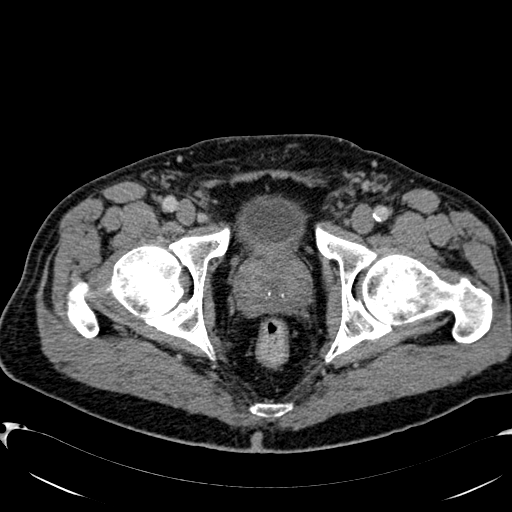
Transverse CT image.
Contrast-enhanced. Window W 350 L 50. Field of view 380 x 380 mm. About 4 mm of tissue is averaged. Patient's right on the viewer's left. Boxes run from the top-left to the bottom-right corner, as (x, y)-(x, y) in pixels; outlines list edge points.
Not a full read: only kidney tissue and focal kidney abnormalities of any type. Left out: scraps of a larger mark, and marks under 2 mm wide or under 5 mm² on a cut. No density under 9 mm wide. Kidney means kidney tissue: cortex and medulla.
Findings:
The slice lies below the level of the kidney, by roughly 19 cm; no kidney tissue is cut.